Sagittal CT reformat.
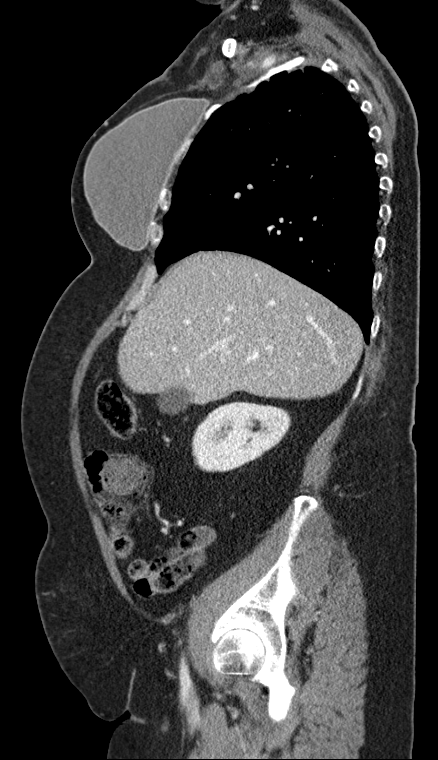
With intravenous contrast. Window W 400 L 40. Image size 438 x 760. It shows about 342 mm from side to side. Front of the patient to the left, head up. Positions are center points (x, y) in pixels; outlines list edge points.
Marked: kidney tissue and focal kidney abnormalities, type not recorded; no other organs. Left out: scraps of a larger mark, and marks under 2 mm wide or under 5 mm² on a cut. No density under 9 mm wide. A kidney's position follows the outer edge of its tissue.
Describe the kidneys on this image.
Right kidney tissue: outline (230, 403) (259, 404) (281, 409) (289, 418) (288, 430) (280, 441) (252, 461) (240, 465) (233, 470) (206, 470) (197, 462) (194, 454) (193, 444) (195, 434) (204, 420) (216, 409).